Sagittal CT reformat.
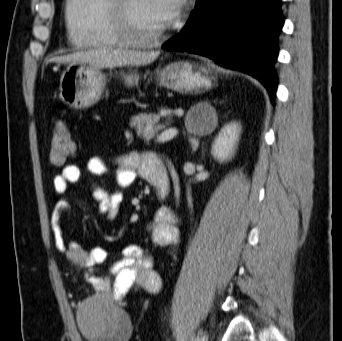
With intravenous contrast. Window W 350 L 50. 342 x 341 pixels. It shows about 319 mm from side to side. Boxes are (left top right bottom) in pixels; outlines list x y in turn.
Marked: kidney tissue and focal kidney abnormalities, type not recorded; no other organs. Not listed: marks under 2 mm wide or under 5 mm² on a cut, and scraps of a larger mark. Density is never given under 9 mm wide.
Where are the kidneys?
Left kidney tissue: outline (232 122 237 122 239 124 240 136 237 142 234 154 226 161 222 161 213 155 214 143 219 136 219 134 224 129 226 125).
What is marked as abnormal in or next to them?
No focal lesion is recorded in the left kidney on this cut.